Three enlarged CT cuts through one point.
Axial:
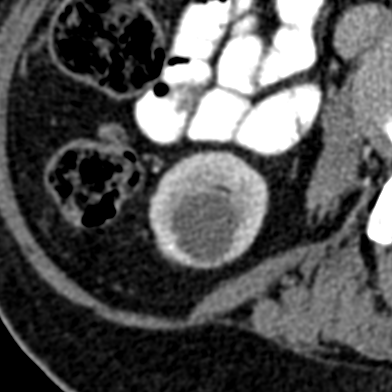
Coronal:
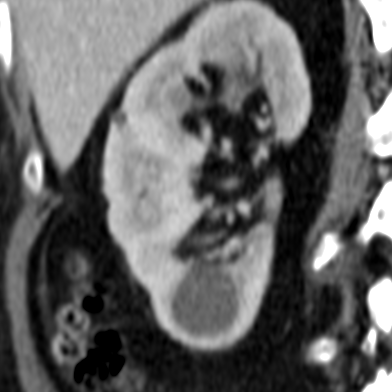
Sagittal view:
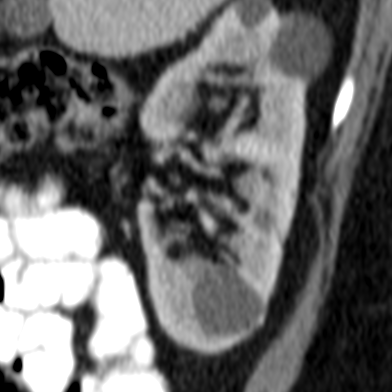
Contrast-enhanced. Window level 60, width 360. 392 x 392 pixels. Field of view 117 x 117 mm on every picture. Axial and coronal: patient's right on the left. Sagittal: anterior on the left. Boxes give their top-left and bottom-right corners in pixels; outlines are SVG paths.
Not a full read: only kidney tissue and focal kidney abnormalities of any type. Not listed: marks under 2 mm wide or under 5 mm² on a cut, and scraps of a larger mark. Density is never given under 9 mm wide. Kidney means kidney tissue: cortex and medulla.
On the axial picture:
Right kidney tissue: outline M199 154L234 155L231 157L245 163L260 178L264 186V220L256 232L253 242L230 263L214 270H193L188 267H177L154 240V233L149 223V205L161 184L184 159H190Z, cut through its lower pole.
20 by 19 mm focal lesion of the right kidney, at x1=172 y1=195 x2=237 y2=260; attenuation near 20 HU, hypodense to the adjacent parenchyma (110 HU).
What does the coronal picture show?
Right kidney tissue: outline M233 0H258L264 2L285 19L296 38L303 56L312 90V104L309 116L300 133L295 138L284 139L279 135L273 109L256 75L225 77L218 68L207 67L202 70L199 77L189 78L186 81L188 98L182 126L201 156L190 181L193 223L177 251L188 266L173 307L175 315L182 327L196 335H217L222 333L236 307L234 291L229 278L220 267L226 251L242 245L253 228L262 223L267 224L271 230L273 245L271 268L256 315L243 334L233 344L221 350L207 352L189 349L159 323V316L142 284L129 266L126 255L109 227V208L103 173L111 125L122 126L124 124L126 120L121 112V107L137 74L151 58L188 31L195 19L213 3Z.
- Focal lesion of the right kidney, at x1=110 y1=111 x2=129 y2=129; under 5 mm on this cut.
- Focal lesion of the right kidney, lower pole, 22 by 18 mm, at x1=171 y1=262 x2=239 y2=337.
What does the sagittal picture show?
Right kidney tissue: in two parts, outline M145 200L153 206L156 237L172 262L205 260L213 266L195 287L194 294L197 301L196 307L199 321L206 333L211 335H241L242 339L232 349L227 350L223 354H197L157 318L150 287L147 256L144 252L139 228V208Z and outline M233 4L243 24L250 30L256 27L267 14L270 7L276 4L282 13L283 25L270 54V59L275 66L291 77L309 80L306 94V137L301 151L297 199L291 227L281 246L278 282L264 316L260 315L257 297L238 271L236 252L242 206L240 155L245 139L256 120L260 100V89L257 81L237 68L210 70L198 78L185 97L182 125L170 137L155 141L147 135L142 126L147 99L154 90L162 73L169 64L178 62L187 56L196 43L212 29L216 19Z.
Focal lesion of the right kidney, lower pole, 22 by 19 mm, at x1=192 y1=262 x2=262 y2=337.
Right renal focal lesion, at x1=234 y1=0 x2=274 y2=32; cut off by the picture's edge.
Focal lesion of the right kidney, 7 by 6 mm, at x1=252 y1=206 x2=274 y2=233.
The right kidney has a focal lesion of 21 by 19 mm, posterior upper pole, at x1=267 y1=7 x2=334 y2=82.
Axial x1=172 y1=195 x2=237 y2=260, coronal x1=171 y1=262 x2=239 y2=337 and sagittal x1=192 y1=262 x2=262 y2=337 show the same focal lesion: right kidney, lower pole, transverse 19 mm, AP 20 mm, craniocaudal 21 mm.